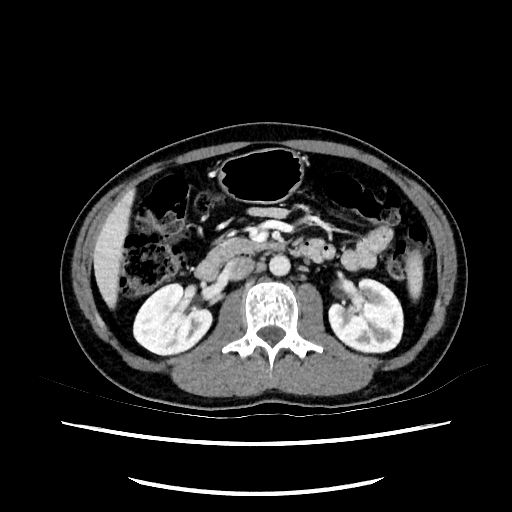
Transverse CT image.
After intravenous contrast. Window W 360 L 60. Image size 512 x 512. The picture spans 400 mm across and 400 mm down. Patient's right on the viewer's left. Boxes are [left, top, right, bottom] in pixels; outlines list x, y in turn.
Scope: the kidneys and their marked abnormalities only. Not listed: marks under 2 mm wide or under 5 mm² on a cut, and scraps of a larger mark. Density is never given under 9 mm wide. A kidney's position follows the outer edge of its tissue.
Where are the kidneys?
Right kidney [131, 282, 214, 357], at the level of its interpolar region. The left renal parenchyma is at [326, 276, 406, 355]; the slice crosses its interpolar region.
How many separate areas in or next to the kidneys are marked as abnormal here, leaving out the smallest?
None.
No focal lesion is recorded in either kidney on this cut.